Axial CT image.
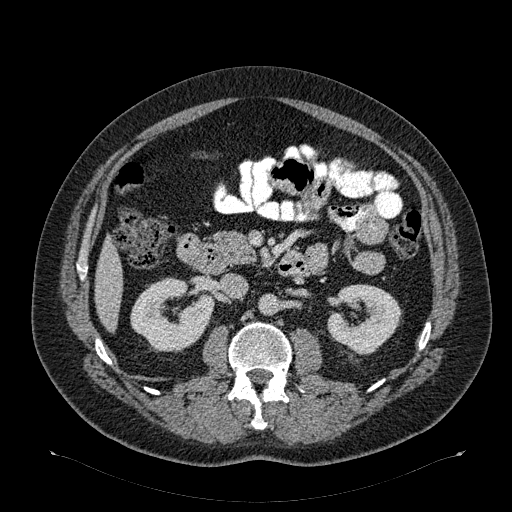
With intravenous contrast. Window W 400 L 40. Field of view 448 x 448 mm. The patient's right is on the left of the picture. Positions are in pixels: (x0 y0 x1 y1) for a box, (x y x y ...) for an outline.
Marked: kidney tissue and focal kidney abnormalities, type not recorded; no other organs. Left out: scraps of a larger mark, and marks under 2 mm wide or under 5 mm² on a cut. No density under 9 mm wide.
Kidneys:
Right kidney tissue: outline (168 278 184 281 184 283 187 286 186 291 182 296 167 299 163 303 160 310 161 317 174 326 180 322 185 311 194 306 195 303 202 296 210 297 213 299 214 302 213 313 211 314 207 326 203 330 198 339 196 339 192 344 185 347 184 349 177 351 157 349 145 335 138 334 131 325 131 317 134 310 134 306 139 296 153 283), cut through its mid portion. Left kidney tissue: outline (354 285 366 285 383 290 393 298 400 308 399 321 394 332 377 349 369 353 357 352 339 343 335 340 329 330 329 320 333 315 337 314 340 315 352 327 355 328 363 323 369 309 368 305 365 302 361 301 351 300 348 302 340 302 339 300 339 294 343 289).
No focal abnormality is marked in either kidney on this image.